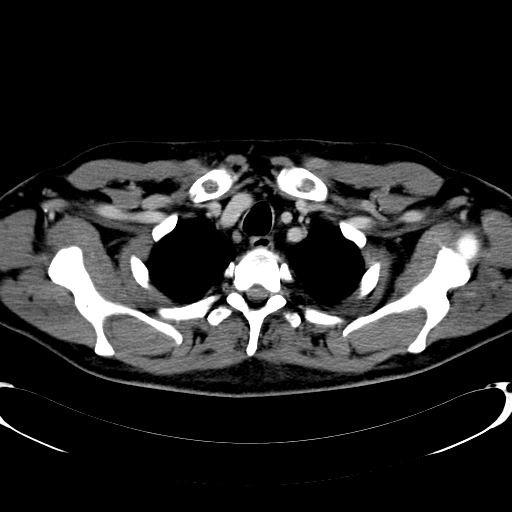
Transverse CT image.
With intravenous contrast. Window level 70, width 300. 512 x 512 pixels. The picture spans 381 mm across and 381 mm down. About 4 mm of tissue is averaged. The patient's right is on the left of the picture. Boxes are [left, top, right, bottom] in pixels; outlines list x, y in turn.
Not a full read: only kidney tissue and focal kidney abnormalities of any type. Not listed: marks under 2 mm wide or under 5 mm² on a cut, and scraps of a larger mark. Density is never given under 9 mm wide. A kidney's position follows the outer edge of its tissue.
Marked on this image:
The slice lies above the level of the kidneys, by roughly 22 cm; no kidney tissue is cut.